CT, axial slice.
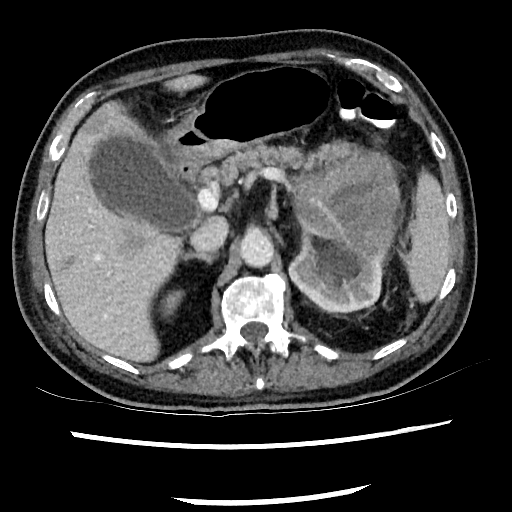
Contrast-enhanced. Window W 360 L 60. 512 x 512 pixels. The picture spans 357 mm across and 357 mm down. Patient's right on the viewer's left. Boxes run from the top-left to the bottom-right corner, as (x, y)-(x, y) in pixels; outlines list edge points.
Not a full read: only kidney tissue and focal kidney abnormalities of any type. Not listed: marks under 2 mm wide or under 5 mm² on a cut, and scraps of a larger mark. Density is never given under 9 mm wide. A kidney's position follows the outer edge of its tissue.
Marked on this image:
Right kidney tissue: outline (174, 291) (184, 291) (185, 293) (184, 297) (182, 298) (181, 303) (176, 308) (174, 314) (168, 318) (163, 318) (162, 315) (159, 313) (159, 305) (161, 304) (163, 298) (166, 295) (173, 293), cut through its upper pole. Left kidney tissue: outline (303, 223) (316, 232) (346, 245) (353, 253) (370, 258) (379, 258) (382, 256) (387, 257) (384, 264) (380, 299) (374, 306) (371, 308) (359, 309) (358, 309) (360, 311) (352, 313) (328, 313) (318, 307) (293, 283) (290, 277) (289, 268) (302, 246).
8.0 x 7.1 cm abnormality of the left kidney, outline (373, 153) (384, 157) (389, 162) (394, 174) (394, 179) (400, 187) (400, 203) (394, 227) (393, 243) (389, 252) (385, 256) (380, 258) (369, 258) (352, 253) (345, 245) (340, 242) (315, 232) (298, 218) (294, 207) (296, 186) (299, 179) (309, 176) (321, 175) (336, 163) (347, 160) (357, 155); attenuation near 65 HU, higher than the kidney tissue beside it (about 30 HU).
No abnormality is recorded in the right kidney on this cut.